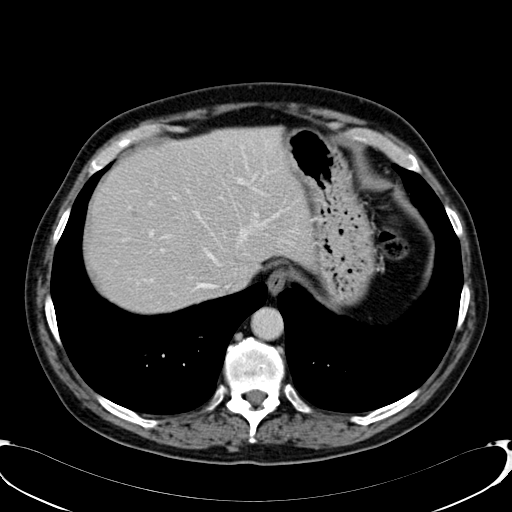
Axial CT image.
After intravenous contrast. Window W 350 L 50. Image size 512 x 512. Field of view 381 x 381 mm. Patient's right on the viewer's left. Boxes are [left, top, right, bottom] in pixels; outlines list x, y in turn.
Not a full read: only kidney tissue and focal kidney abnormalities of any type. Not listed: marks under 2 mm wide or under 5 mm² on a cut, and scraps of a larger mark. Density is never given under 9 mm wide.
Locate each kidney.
The slice lies above the level of the kidneys, by roughly 6 cm; no kidney tissue is cut.
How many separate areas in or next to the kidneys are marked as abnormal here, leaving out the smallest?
None.